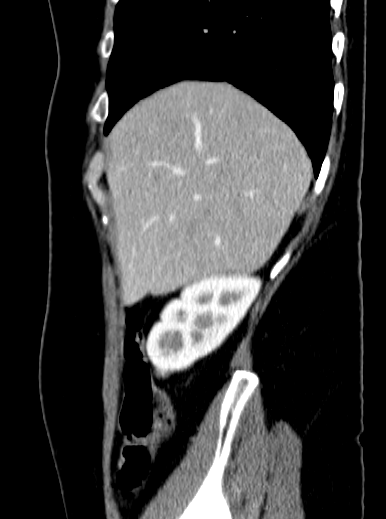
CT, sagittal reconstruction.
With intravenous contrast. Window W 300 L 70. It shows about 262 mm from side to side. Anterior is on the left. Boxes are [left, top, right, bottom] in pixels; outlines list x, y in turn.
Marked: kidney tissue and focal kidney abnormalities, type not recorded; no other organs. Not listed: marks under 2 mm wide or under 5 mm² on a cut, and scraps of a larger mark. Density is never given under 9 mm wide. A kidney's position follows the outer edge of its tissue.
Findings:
The right renal parenchyma is at [145, 273, 264, 377].
No focal abnormality is marked in the right kidney on this image.